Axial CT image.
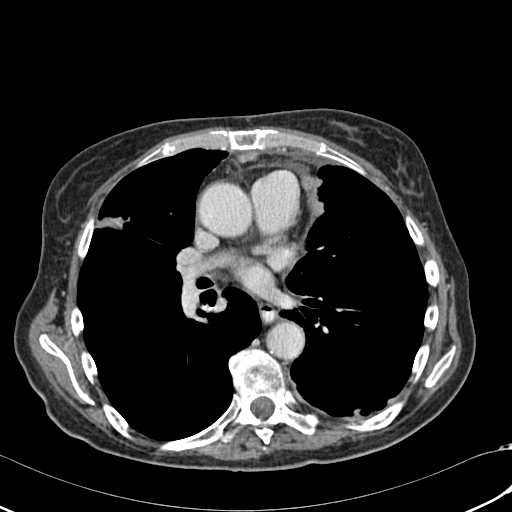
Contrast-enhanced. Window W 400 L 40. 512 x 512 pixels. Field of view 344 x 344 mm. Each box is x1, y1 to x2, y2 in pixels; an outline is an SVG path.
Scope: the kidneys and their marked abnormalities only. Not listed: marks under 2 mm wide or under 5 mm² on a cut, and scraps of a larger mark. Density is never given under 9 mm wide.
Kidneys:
The slice lies above the level of the kidneys, by about 11 cm; no kidney tissue is cut.